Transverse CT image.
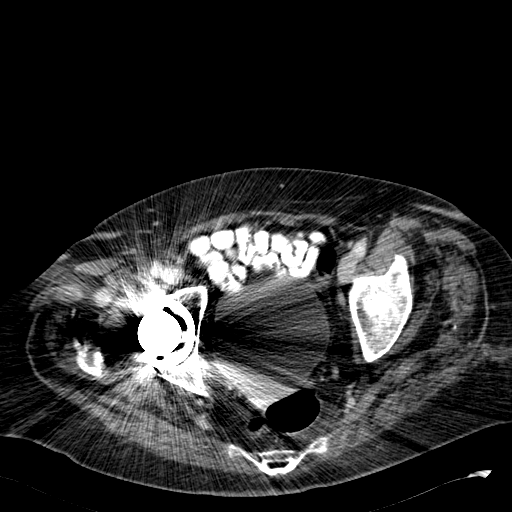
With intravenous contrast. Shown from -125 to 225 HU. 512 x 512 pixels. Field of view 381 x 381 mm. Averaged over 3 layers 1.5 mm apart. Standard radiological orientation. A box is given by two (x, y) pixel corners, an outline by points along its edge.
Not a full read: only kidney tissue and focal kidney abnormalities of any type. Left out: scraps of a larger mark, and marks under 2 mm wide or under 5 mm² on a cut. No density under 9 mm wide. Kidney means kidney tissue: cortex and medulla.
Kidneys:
This slice is about 12 cm below the level of the kidneys and shows no kidney.